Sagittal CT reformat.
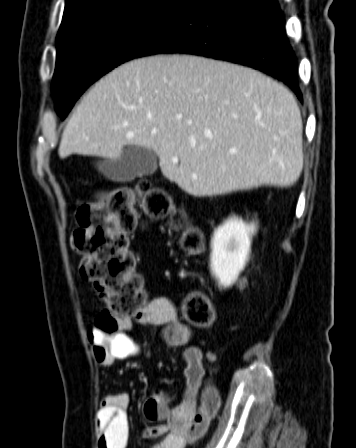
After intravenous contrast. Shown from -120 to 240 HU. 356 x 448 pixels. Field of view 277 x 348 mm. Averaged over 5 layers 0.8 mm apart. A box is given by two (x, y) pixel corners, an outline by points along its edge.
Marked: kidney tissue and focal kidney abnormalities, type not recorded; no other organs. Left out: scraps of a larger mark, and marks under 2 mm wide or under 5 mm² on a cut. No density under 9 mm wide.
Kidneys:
Right kidney (208, 214)-(258, 290).
Lesion of the right kidney, lower pole, 10 x 7 mm, at (234, 279)-(249, 290).